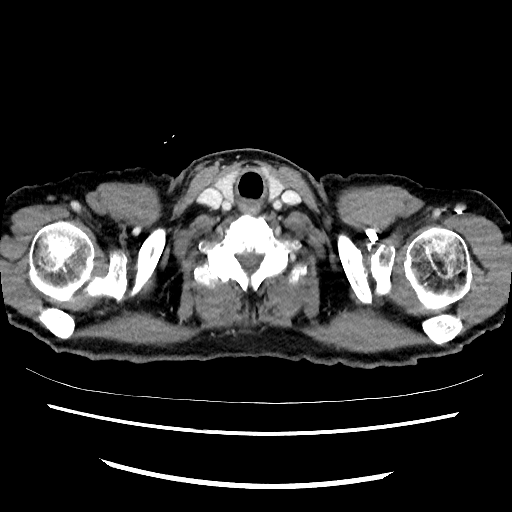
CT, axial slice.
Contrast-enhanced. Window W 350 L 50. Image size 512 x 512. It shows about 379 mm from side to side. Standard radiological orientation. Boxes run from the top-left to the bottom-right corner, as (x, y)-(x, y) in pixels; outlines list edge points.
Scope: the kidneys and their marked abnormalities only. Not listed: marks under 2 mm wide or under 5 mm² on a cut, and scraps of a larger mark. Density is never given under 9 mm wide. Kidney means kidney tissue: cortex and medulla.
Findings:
The slice lies above the level of the kidneys, by about 30 cm; no kidney tissue is cut.